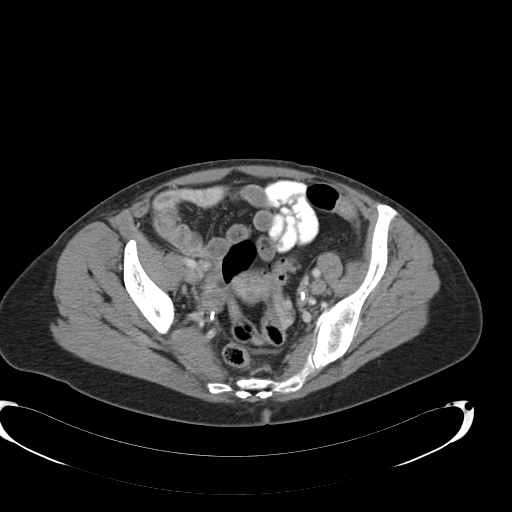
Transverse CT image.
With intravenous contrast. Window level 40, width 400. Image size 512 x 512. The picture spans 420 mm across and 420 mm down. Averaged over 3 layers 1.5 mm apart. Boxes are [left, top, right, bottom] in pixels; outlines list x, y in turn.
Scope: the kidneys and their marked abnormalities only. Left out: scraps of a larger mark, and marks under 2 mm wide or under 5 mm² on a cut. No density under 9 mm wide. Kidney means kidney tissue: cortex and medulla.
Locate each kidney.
The slice lies below the level of the kidneys, by roughly 12 cm; no kidney tissue is cut.
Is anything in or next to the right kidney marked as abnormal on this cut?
No.
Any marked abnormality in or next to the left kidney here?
No.